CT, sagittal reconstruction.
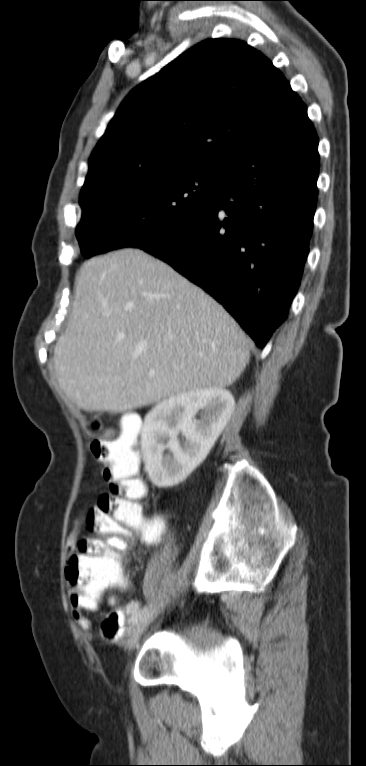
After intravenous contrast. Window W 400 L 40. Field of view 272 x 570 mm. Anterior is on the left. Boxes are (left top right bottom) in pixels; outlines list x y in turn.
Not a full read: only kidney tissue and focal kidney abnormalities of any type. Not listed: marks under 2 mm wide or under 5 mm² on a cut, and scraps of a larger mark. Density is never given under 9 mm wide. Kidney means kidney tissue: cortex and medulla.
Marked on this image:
The right renal parenchyma is at (140 386 237 490).
No abnormality is recorded in the right kidney on this cut.